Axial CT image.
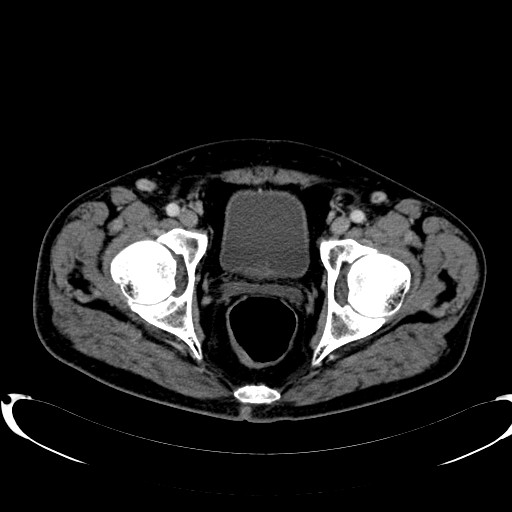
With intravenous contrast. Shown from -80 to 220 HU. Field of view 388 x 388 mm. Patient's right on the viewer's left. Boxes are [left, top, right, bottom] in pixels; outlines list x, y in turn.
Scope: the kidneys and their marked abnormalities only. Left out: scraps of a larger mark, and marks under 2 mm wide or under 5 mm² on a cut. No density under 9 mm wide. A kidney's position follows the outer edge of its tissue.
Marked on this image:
This slice is about 15 cm below the level of the kidneys and shows no kidney.